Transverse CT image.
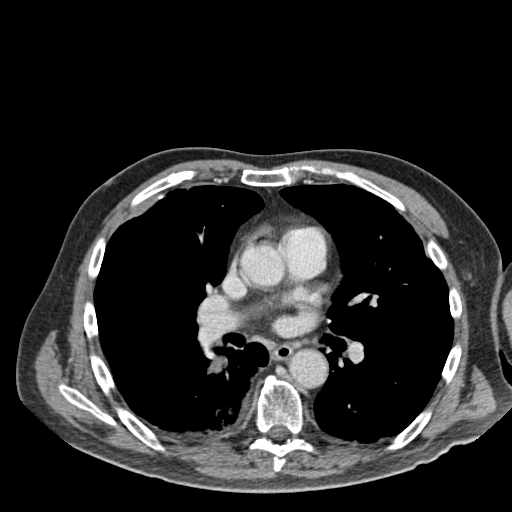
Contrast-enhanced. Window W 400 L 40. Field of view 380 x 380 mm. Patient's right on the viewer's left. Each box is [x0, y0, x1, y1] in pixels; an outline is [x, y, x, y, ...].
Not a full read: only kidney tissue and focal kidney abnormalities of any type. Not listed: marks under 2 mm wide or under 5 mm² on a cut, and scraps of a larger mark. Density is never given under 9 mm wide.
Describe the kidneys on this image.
This slice is roughly 14 cm above the level of the kidney and shows no kidney.